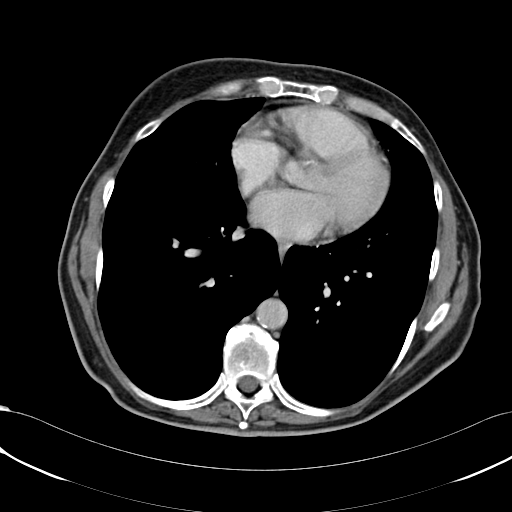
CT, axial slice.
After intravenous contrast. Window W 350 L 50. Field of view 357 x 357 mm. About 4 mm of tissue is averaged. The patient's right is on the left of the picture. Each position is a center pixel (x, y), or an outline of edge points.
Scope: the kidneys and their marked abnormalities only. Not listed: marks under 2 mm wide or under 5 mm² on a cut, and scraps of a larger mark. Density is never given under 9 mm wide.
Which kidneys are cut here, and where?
No kidney is on this slice, which lies about 12 cm above the level of the kidneys.
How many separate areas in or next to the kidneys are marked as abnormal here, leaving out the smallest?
None.